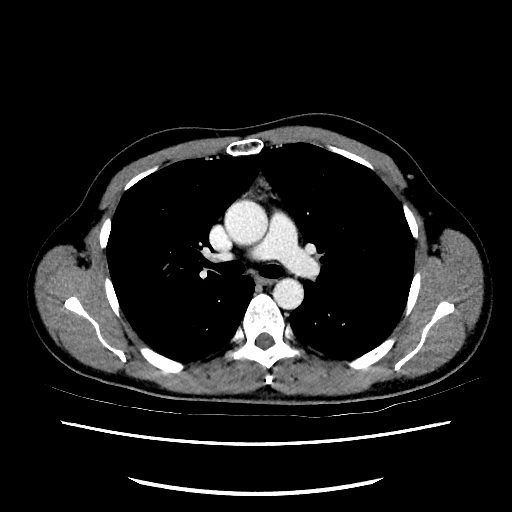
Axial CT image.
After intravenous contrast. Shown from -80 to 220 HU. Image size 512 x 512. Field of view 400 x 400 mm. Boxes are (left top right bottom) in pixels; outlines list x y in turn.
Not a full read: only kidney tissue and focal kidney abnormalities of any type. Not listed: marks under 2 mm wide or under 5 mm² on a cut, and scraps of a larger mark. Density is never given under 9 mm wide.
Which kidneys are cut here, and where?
The slice lies above the level of the kidneys, by about 18 cm; no kidney tissue is cut.
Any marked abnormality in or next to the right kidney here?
No.
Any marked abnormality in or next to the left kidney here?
No.